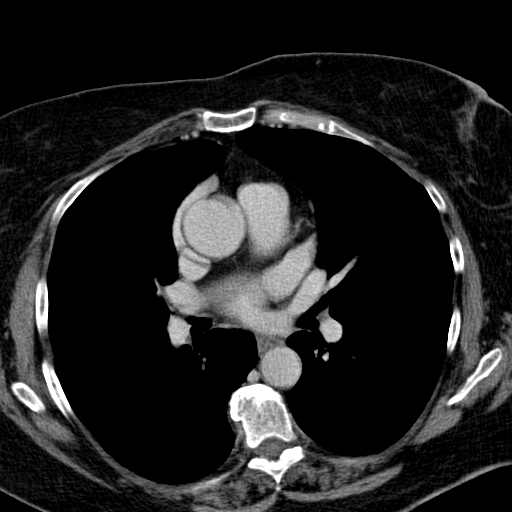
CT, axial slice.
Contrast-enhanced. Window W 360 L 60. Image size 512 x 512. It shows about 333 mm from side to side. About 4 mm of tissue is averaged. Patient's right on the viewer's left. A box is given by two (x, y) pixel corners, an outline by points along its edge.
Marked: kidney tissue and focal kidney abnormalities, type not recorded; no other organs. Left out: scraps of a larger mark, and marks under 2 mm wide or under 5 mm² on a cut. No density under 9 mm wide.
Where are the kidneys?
This slice is roughly 13 cm above the level of the kidneys and shows no kidney.
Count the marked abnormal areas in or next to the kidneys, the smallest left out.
None.